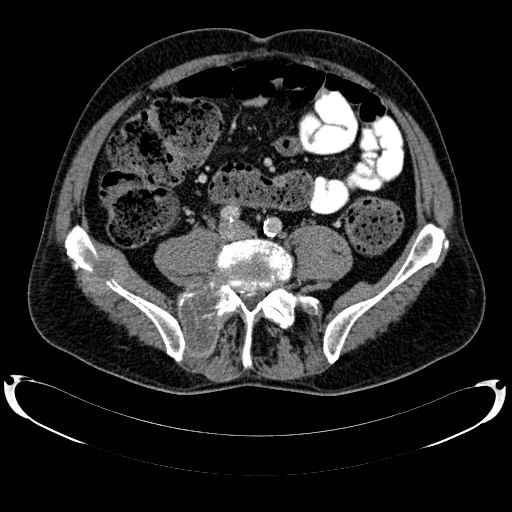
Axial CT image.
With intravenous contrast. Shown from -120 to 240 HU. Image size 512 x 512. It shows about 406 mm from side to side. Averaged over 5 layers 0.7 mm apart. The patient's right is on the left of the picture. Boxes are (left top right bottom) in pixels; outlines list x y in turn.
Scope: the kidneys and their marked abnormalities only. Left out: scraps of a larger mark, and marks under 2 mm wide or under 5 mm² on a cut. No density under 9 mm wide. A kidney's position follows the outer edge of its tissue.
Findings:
No kidney is on this slice, which lies roughly 4 cm below the level of the kidneys.